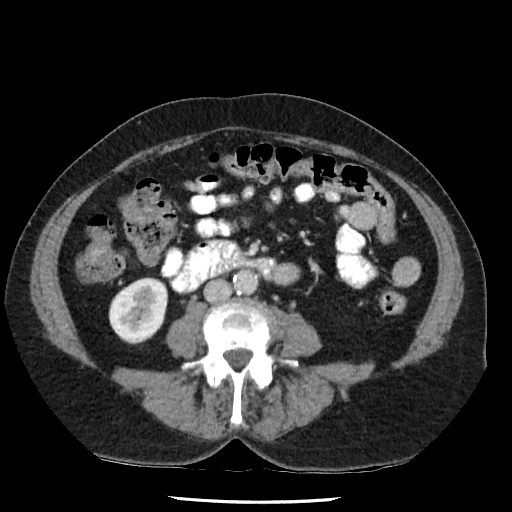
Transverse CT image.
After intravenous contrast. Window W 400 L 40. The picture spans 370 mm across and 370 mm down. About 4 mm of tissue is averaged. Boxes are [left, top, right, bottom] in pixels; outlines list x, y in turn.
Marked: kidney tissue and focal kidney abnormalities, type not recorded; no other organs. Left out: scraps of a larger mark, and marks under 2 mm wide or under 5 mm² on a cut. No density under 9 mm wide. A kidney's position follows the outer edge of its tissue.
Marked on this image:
The right renal parenchyma is at [108, 276, 169, 343], at the level of its lower pole. This cut lies at the very end of the left kidney.
No focal abnormality is marked in the right kidney on this image.